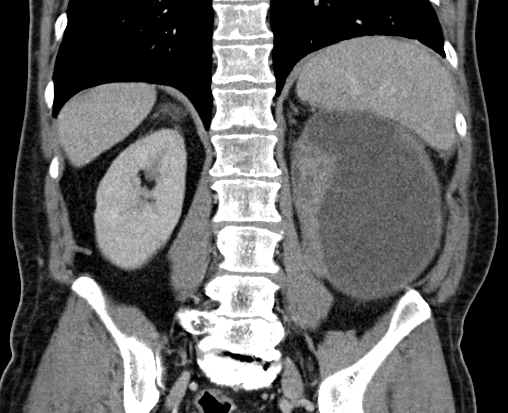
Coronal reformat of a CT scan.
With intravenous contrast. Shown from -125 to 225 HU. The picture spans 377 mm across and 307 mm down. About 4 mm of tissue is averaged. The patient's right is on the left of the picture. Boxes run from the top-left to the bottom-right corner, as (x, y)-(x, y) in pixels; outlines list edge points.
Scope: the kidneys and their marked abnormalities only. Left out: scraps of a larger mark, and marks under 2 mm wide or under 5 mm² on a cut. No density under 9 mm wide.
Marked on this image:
Right kidney (93, 127)-(189, 269). Left kidney tissue: in two parts, outline (302, 138) (308, 146) (322, 152) (335, 161) (326, 194) (318, 204) (315, 214) (316, 225) (321, 234) (321, 240) (318, 245) (318, 247) (322, 256) (323, 264) (326, 269) (326, 273) (324, 275) (317, 275) (314, 272) (305, 254) (304, 229) (299, 210) (291, 195) (291, 162) (295, 150) and outline (399, 127) (405, 128) (409, 131) (427, 149) (432, 170) (427, 167) (418, 154) (404, 141) (401, 136).
- Focal abnormality of the left kidney, 144 by 106 mm, outline (323, 113) (356, 113) (377, 117) (384, 121) (397, 125) (400, 129) (404, 140) (423, 159) (436, 179) (438, 190) (437, 206) (442, 223) (441, 240) (436, 255) (426, 272) (403, 289) (392, 292) (390, 296) (378, 299) (355, 298) (331, 287) (328, 281) (320, 277) (326, 272) (326, 270) (323, 266) (322, 258) (318, 248) (321, 236) (316, 226) (315, 212) (318, 203) (327, 190) (334, 165) (334, 161) (321, 152) (307, 146) (304, 141) (304, 135) (313, 117); mean about 10 HU, close to water in density.
No focal abnormality is recorded in the right kidney on this cut.